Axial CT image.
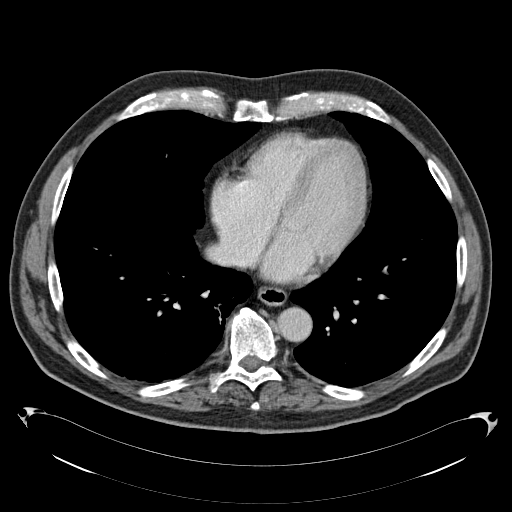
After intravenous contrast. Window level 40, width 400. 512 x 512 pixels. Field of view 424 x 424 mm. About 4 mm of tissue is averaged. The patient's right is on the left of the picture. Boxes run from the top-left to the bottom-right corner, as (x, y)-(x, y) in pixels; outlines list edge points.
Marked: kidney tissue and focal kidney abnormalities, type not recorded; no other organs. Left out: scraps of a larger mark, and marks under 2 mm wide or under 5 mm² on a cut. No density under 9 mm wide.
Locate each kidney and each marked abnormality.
The slice lies above the level of the kidney, by about 9 cm; no kidney tissue is cut.